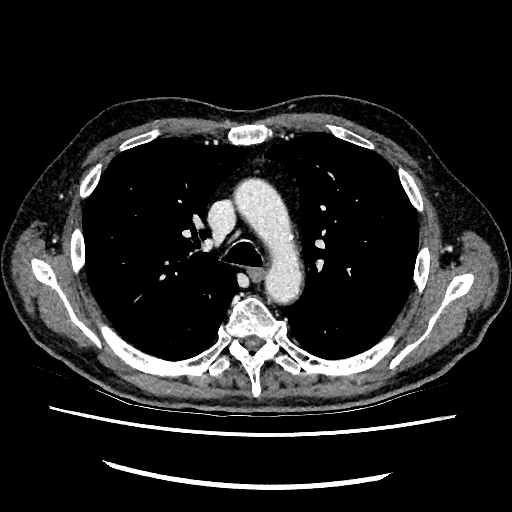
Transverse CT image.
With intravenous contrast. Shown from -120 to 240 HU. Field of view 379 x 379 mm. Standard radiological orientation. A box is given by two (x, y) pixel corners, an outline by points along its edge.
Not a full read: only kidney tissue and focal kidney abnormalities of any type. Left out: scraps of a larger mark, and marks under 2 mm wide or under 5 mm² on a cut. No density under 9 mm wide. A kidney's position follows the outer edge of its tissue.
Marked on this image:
This slice is about 19 cm above the level of the kidneys and shows no kidney.